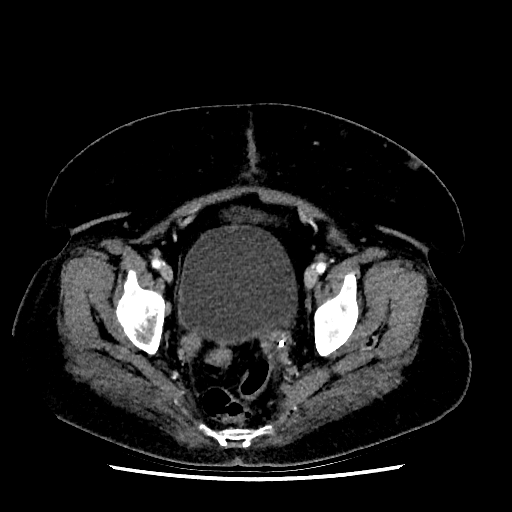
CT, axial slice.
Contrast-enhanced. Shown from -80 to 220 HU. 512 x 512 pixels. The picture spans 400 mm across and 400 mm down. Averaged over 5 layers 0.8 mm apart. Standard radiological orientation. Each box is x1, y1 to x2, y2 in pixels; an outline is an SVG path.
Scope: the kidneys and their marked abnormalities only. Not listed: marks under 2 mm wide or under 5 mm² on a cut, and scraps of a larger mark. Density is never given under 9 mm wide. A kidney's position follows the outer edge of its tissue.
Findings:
No kidney is on this slice, which lies about 11 cm below the level of the kidneys.